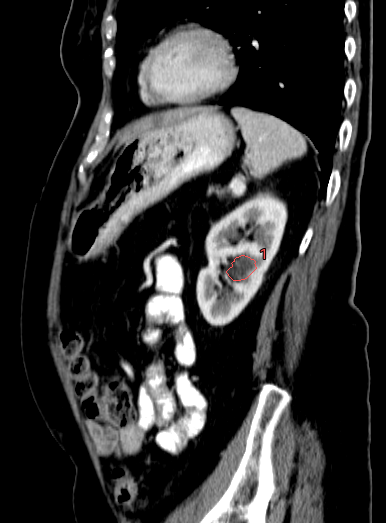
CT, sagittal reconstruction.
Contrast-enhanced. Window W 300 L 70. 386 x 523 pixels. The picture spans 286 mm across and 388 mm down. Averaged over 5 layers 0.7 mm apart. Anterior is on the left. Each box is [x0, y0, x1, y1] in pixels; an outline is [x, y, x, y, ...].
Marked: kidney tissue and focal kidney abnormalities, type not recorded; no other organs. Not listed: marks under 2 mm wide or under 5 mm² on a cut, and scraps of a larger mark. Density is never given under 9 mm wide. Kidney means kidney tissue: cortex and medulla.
Left kidney [195, 192, 289, 329].
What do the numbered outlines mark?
1. 21 mm abnormality of the left kidney, middle third, about 15 HU inside, darker than the nearby kidney tissue (about 140 HU).